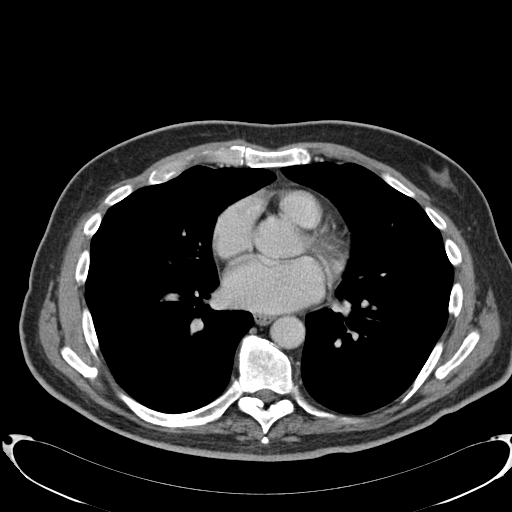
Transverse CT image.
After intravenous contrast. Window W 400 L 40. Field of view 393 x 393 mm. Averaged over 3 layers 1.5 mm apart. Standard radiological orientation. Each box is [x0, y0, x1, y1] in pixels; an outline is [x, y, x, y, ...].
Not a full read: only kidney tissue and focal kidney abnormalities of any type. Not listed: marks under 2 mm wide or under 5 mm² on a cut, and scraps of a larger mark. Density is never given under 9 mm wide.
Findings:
This slice is about 13 cm above the level of the kidneys and shows no kidney.